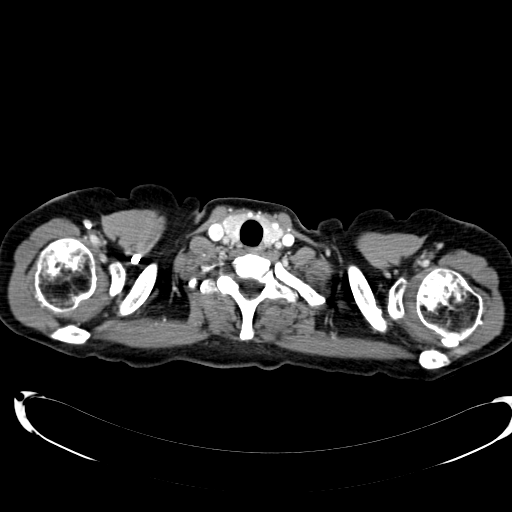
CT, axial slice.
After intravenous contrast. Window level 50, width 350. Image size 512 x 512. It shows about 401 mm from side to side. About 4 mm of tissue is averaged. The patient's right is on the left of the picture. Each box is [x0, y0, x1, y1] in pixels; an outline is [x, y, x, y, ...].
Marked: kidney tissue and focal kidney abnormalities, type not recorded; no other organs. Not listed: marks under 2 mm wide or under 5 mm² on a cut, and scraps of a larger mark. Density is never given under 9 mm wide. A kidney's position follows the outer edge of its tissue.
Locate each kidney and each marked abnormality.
This slice is roughly 29 cm above the level of the kidneys and shows no kidney.